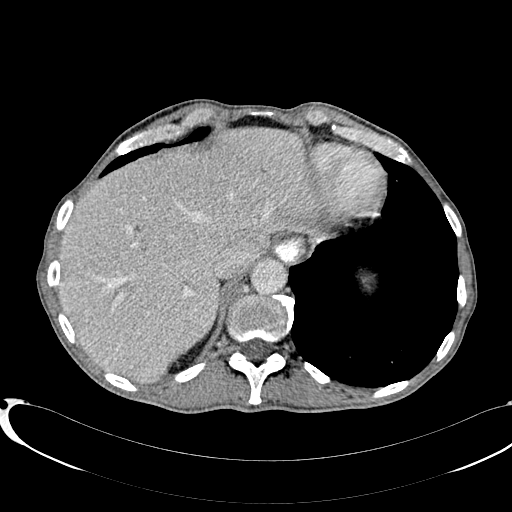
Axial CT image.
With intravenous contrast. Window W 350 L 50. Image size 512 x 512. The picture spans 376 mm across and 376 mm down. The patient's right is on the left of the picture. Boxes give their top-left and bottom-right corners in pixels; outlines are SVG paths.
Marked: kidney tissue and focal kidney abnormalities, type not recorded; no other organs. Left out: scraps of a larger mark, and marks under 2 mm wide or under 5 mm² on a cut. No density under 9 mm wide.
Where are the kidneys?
This slice is less than 3 cm above the level of the kidneys and shows no kidney.
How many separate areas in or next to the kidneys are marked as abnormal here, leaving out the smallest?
None.